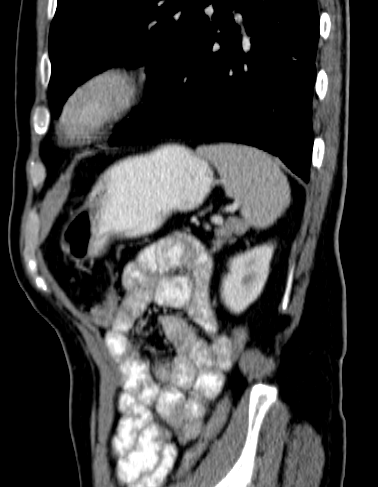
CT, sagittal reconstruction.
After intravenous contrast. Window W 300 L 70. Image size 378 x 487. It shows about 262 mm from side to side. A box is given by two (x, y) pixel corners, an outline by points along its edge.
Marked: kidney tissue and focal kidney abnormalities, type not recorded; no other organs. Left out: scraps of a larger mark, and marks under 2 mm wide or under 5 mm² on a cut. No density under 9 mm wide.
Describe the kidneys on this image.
The left renal parenchyma is at (220, 239)-(276, 312).
No focal abnormality is recorded in the left kidney on this cut.